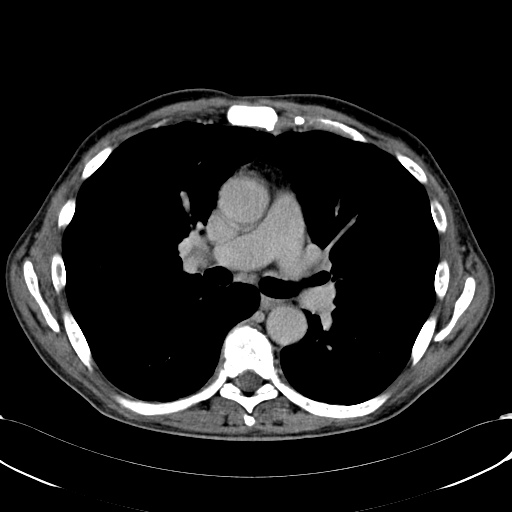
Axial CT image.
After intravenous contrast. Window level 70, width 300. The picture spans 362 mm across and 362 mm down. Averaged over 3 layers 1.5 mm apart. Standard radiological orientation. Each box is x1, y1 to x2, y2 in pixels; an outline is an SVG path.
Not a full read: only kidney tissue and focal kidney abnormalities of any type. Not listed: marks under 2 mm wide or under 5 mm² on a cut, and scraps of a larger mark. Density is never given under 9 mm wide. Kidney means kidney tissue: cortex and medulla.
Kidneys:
The slice lies above the level of the kidneys, by roughly 15 cm; no kidney tissue is cut.